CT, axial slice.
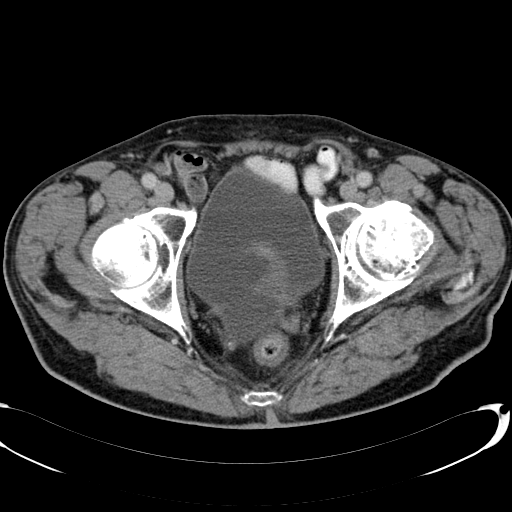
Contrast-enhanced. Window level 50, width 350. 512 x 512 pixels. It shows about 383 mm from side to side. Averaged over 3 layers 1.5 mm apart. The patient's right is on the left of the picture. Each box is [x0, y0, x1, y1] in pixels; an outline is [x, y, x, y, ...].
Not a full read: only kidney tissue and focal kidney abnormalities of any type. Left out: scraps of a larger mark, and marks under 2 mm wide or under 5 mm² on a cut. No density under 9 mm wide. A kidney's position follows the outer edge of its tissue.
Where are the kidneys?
No kidney is on this slice, which lies roughly 10 cm below the level of the kidneys.
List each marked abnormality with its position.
None.